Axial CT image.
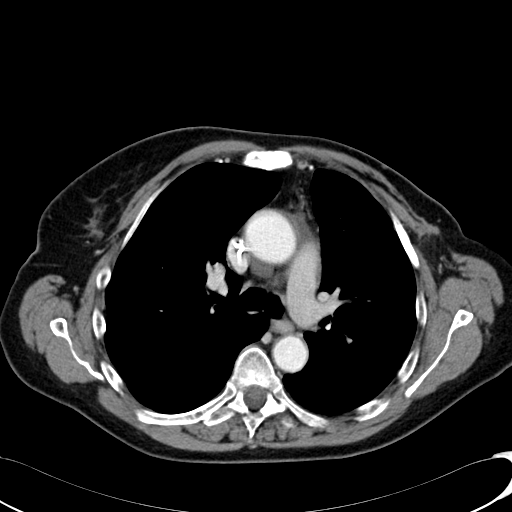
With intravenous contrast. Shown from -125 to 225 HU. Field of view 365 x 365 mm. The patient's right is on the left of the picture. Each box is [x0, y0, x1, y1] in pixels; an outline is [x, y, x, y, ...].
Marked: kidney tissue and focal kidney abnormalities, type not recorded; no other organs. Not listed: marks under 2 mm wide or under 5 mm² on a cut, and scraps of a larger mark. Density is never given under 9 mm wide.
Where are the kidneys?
No kidney is on this slice, which lies about 14 cm above the level of the kidneys.
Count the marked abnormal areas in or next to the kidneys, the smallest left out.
None.